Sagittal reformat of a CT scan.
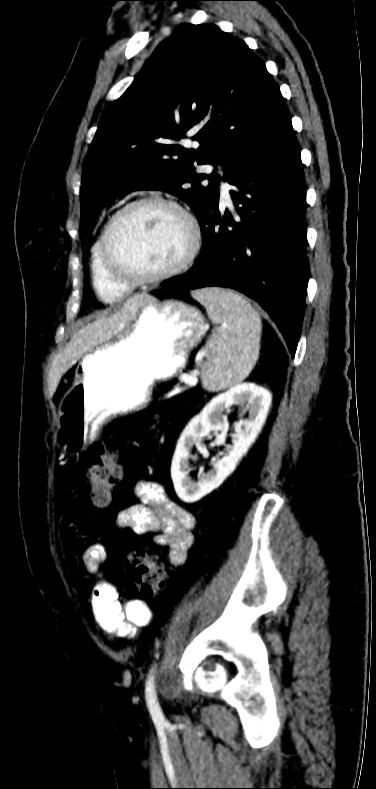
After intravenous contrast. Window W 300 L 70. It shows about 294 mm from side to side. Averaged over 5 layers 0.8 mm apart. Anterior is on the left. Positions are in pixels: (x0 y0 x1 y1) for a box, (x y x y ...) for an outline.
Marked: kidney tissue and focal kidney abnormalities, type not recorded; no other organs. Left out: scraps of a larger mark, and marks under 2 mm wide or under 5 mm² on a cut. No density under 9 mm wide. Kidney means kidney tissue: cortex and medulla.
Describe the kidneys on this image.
Left kidney tissue: outline (241 382 252 382 262 387 271 394 272 401 268 409 265 421 258 435 253 441 252 445 240 458 234 470 199 501 192 503 184 502 180 500 171 478 172 457 175 453 176 445 180 439 180 436 191 419 197 415 210 400).
No abnormality is recorded in the left kidney on this cut.